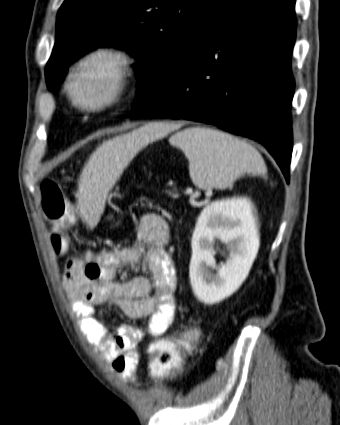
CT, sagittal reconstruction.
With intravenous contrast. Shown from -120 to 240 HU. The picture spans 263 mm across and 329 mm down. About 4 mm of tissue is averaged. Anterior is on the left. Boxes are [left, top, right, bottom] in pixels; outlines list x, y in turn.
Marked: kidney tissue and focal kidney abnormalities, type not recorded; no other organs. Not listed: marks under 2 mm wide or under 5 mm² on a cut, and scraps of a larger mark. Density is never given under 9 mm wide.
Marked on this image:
Left kidney [187, 196, 262, 308].
No focal abnormality is marked in the left kidney on this image.